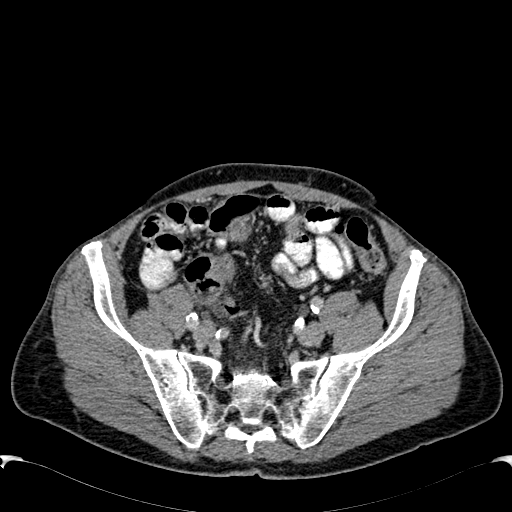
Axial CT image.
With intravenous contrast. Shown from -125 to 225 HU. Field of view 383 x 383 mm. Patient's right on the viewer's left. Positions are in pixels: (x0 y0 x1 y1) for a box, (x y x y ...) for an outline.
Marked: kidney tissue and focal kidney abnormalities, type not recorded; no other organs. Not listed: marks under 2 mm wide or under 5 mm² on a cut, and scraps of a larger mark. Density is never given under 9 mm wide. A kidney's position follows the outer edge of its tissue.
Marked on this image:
The slice lies below the level of the kidneys, by about 9 cm; no kidney tissue is cut.